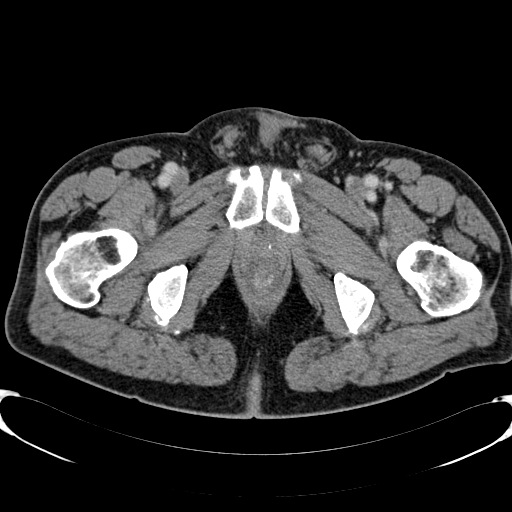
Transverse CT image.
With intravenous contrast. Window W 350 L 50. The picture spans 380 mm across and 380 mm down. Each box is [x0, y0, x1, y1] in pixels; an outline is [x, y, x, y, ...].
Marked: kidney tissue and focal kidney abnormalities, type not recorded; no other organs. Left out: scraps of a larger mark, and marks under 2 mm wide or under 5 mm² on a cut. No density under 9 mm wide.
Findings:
This slice is roughly 20 cm below the level of the kidneys and shows no kidney.